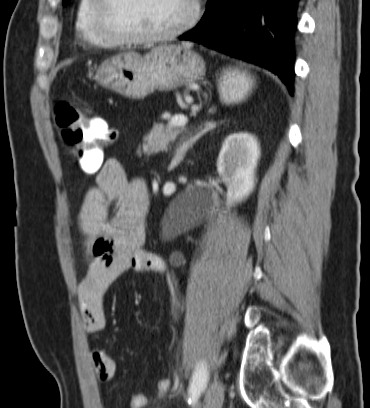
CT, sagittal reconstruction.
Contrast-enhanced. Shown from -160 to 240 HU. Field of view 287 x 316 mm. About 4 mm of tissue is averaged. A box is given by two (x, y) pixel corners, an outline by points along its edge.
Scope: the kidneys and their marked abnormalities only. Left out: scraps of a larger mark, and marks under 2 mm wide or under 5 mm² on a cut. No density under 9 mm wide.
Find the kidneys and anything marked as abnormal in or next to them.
Left kidney tissue: outline (238, 132) (250, 132) (256, 136) (260, 144) (260, 158) (256, 166) (255, 185) (245, 199) (240, 202) (230, 203) (226, 199) (227, 189) (217, 168) (217, 158) (224, 140) (230, 134).
The left kidney shows no marked focal abnormality here.